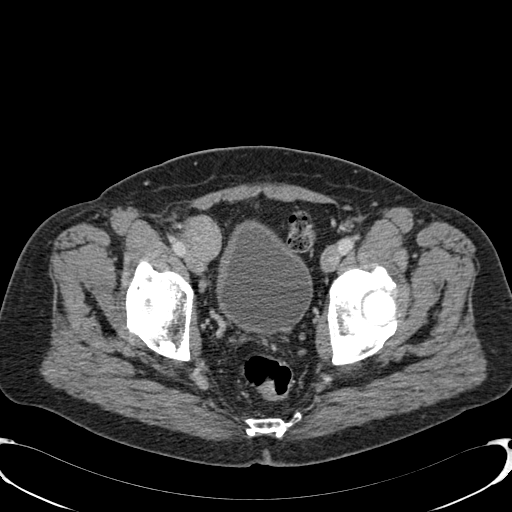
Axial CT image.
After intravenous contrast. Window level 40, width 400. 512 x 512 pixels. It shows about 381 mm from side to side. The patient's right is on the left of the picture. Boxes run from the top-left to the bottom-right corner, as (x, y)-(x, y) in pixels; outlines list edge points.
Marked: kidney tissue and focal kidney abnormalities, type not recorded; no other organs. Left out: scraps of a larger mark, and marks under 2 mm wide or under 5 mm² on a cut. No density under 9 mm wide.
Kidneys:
This slice is about 15 cm below the level of the kidneys and shows no kidney.